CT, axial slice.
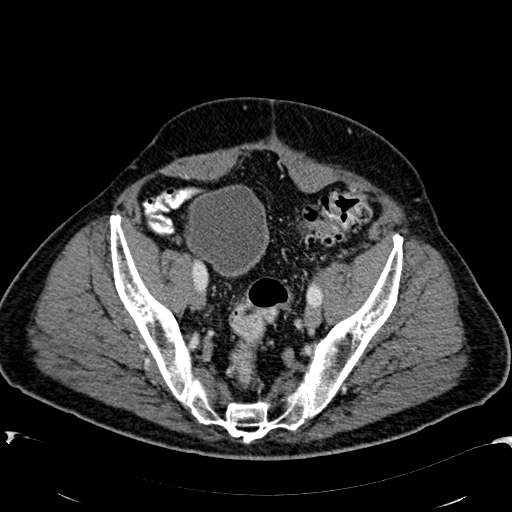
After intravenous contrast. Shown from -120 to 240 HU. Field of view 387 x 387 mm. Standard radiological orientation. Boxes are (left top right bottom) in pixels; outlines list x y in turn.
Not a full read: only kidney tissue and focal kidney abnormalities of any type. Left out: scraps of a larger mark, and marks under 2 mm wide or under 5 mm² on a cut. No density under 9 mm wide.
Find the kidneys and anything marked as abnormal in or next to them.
No kidney is on this slice, which lies roughly 12 cm below the level of the kidneys.